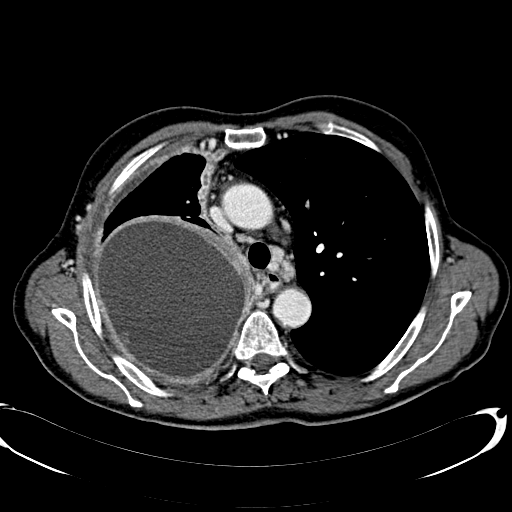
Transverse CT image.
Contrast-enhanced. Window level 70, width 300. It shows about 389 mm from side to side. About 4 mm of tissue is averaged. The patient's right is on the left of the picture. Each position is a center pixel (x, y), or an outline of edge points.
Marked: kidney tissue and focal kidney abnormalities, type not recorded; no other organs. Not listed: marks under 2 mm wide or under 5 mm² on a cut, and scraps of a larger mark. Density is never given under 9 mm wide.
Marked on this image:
This slice is roughly 19 cm above the level of the kidney and shows no kidney.